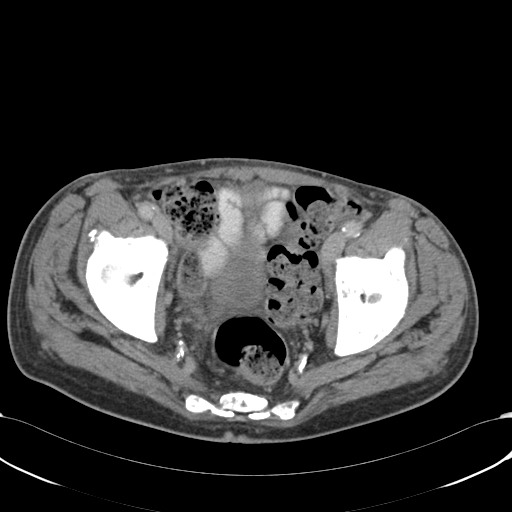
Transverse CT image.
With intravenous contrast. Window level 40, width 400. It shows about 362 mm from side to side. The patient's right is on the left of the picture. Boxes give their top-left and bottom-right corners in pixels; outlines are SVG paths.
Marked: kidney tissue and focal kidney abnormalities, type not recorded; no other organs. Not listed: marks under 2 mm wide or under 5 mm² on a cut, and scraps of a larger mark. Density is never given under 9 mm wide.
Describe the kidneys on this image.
No kidney is on this slice, which lies about 13 cm below the level of the kidneys.